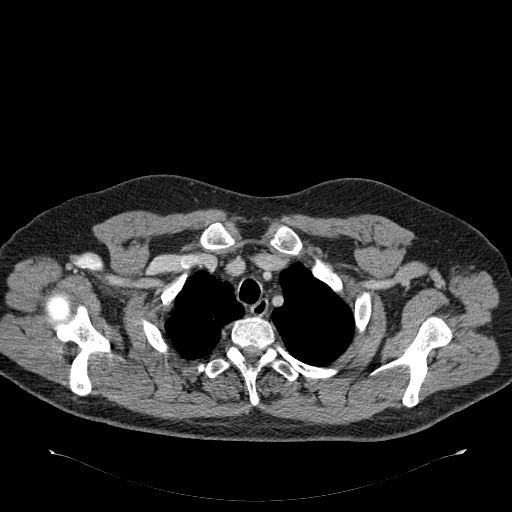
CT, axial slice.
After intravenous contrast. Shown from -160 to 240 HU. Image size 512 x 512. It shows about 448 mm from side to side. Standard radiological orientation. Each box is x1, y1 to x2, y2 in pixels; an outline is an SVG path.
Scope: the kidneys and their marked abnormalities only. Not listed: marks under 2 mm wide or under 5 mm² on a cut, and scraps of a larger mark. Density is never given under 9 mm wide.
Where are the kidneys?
No kidney is on this slice, which lies about 26 cm above the level of the kidneys.
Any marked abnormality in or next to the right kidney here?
No.
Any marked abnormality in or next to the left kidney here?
No.